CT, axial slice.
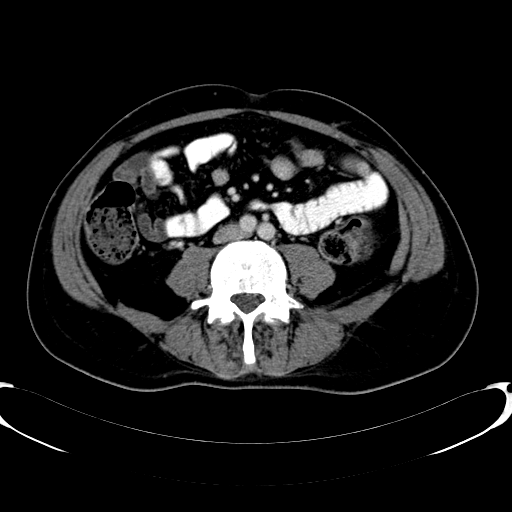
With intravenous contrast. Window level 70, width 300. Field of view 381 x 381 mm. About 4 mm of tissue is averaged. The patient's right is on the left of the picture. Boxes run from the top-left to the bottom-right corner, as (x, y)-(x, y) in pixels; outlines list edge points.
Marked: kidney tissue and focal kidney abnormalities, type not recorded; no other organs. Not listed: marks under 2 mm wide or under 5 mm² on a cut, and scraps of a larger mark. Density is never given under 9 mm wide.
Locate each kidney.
This slice is less than 3 cm below the level of the kidneys and shows no kidney.
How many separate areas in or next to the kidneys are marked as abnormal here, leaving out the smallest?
None.